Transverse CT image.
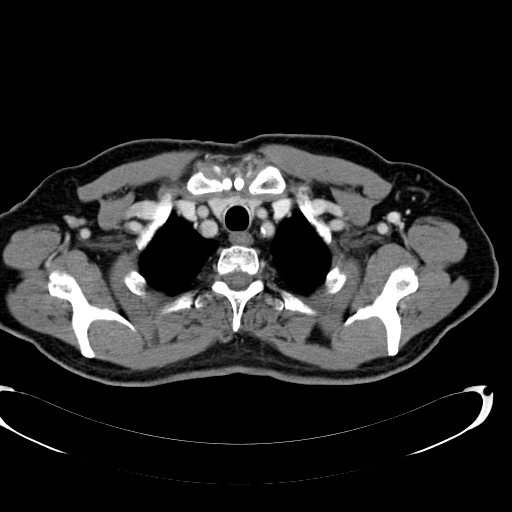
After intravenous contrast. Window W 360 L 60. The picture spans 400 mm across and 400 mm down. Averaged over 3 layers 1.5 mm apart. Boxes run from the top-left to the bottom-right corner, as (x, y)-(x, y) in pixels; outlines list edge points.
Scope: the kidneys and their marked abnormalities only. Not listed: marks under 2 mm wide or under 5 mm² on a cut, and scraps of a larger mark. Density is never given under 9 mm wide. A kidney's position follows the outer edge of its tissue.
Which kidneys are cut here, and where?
The slice lies above the level of the kidney, by roughly 27 cm; no kidney tissue is cut.
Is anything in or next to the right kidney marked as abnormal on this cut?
No.
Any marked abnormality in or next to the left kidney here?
No.